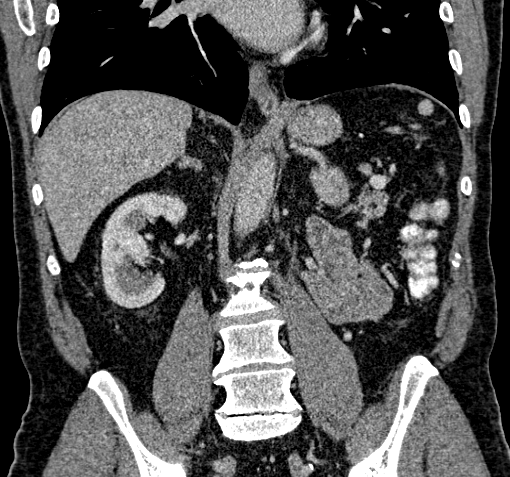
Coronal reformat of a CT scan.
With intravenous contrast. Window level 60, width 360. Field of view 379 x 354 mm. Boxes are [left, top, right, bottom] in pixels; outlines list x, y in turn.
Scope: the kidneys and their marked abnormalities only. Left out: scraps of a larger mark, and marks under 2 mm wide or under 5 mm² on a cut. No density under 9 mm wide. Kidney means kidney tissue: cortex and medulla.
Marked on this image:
Right kidney [100, 190, 189, 309]. There is no left kidney.
The right kidney shows no marked focal lesion here.